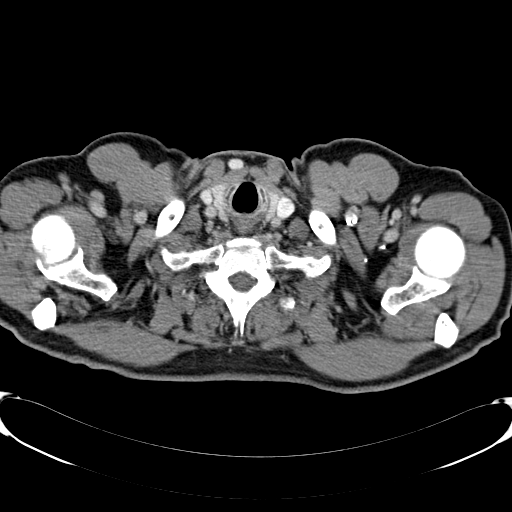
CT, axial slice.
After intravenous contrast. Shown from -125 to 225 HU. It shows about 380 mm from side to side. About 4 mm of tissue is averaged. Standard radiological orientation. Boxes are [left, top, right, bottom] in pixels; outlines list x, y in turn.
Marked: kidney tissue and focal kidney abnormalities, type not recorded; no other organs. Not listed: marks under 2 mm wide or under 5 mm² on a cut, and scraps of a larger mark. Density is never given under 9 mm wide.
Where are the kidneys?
This slice is about 28 cm above the level of the kidneys and shows no kidney.
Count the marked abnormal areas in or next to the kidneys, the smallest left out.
None.